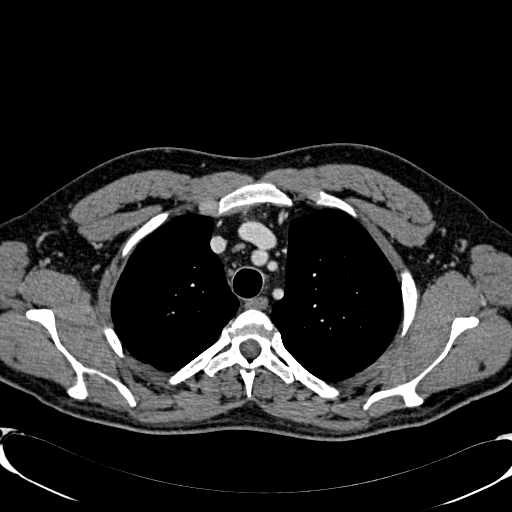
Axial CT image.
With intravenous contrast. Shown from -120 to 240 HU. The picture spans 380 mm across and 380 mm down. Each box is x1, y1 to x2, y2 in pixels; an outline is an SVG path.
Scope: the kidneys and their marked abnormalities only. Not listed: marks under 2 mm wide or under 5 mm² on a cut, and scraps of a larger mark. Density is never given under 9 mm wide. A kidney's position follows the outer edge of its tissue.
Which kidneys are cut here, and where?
The slice lies above the level of the kidneys, by about 20 cm; no kidney tissue is cut.
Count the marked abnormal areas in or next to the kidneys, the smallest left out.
None.